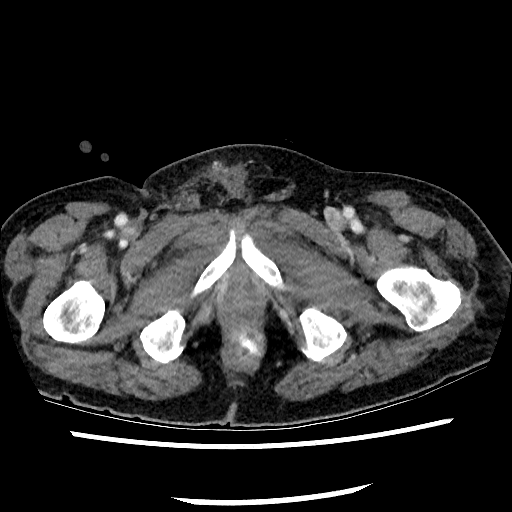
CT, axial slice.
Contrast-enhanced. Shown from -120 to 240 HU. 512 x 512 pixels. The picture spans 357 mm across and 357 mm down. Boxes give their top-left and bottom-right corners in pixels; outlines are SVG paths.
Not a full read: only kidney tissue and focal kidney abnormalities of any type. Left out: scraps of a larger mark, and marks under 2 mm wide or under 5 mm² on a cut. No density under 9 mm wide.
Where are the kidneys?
The slice lies below the level of the kidneys, by about 15 cm; no kidney tissue is cut.
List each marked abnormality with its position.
None.